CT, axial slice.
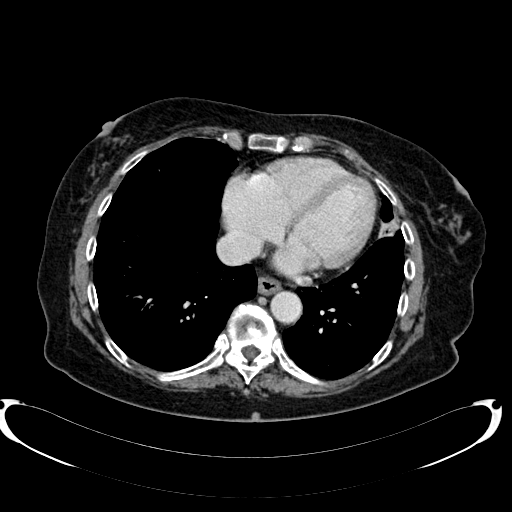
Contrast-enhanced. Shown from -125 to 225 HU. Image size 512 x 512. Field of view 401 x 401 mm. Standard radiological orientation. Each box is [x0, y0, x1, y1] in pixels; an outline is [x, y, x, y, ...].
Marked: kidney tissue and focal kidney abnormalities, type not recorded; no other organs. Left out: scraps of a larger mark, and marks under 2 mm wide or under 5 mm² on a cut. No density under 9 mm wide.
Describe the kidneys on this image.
No kidney is on this slice, which lies about 7 cm above the level of the kidneys.